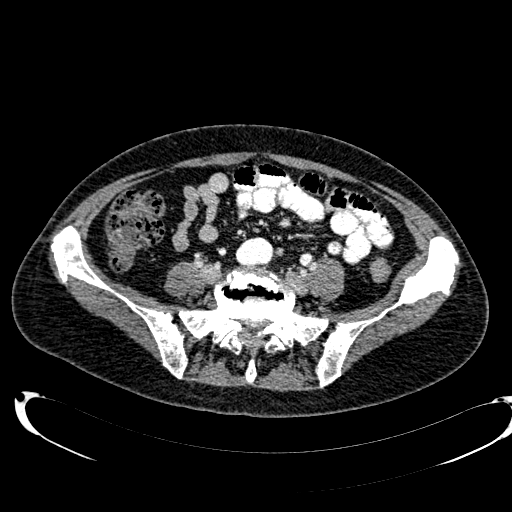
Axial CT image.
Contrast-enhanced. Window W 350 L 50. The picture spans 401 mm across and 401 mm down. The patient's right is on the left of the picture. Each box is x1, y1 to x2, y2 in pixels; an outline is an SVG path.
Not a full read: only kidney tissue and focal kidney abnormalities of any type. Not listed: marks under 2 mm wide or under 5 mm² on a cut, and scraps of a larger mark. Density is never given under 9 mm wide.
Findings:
No kidney is on this slice, which lies less than 3 cm below the level of the kidneys.